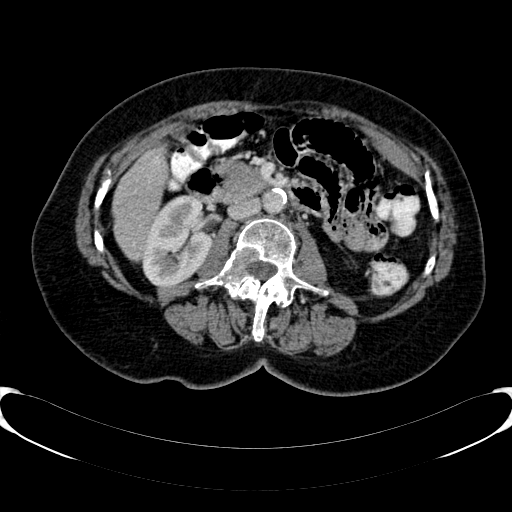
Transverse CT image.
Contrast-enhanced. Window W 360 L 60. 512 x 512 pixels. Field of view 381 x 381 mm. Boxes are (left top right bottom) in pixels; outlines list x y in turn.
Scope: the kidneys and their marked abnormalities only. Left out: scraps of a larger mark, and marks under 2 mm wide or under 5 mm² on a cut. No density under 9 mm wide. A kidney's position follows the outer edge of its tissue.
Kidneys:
Right kidney tissue: outline (179 196 189 196 197 199 202 204 202 210 195 221 190 225 189 235 181 247 176 252 171 251 167 254 177 261 182 252 192 241 193 236 198 231 202 231 207 235 210 235 212 237 212 245 208 257 192 276 176 284 159 287 153 285 145 277 142 255 145 246 149 240 149 234 157 214 167 204 172 201 174 199 173 198 177 198). This cut lies at the very end of the left kidney.
The right kidney shows no marked abnormality here.